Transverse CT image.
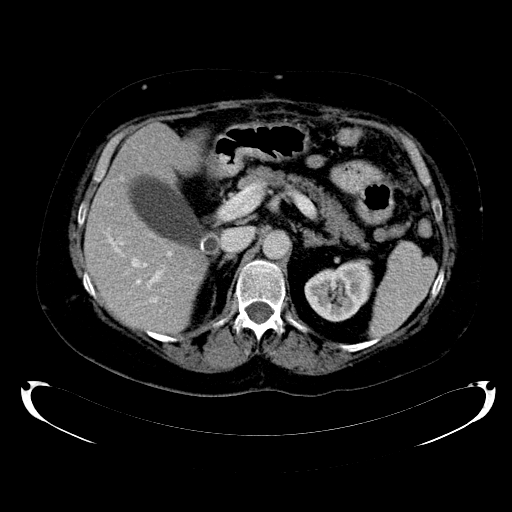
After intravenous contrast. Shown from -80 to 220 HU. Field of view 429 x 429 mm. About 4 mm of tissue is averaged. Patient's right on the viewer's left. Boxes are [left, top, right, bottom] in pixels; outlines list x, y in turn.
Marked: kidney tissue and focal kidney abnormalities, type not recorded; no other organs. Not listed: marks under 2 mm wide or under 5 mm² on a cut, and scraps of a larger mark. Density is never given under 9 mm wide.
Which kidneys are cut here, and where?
No right kidney on this image. Left kidney tissue: outline [358, 260, 368, 261, 368, 266, 372, 276, 372, 285, 368, 300, 360, 307, 356, 314, 350, 319, 344, 321, 335, 322, 327, 320, 324, 317, 317, 314, 311, 308, 305, 296, 304, 288, 308, 280, 321, 271, 336, 270, 341, 265, 350, 263, 351, 261], cut through its upper pole.
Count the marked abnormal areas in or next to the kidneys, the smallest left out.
None.
The left kidney shows no marked focal abnormality here.